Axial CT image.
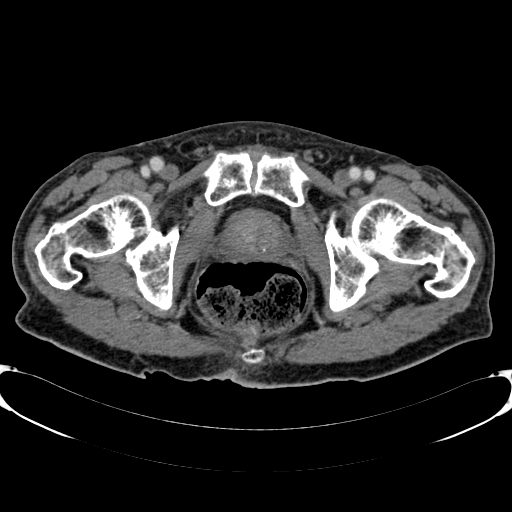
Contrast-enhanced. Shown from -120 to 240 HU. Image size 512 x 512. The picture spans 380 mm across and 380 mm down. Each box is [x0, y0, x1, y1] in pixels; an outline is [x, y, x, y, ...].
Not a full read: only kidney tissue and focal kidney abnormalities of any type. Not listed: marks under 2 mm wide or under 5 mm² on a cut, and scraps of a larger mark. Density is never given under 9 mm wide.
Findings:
The slice lies below the level of the kidneys, by roughly 21 cm; no kidney tissue is cut.